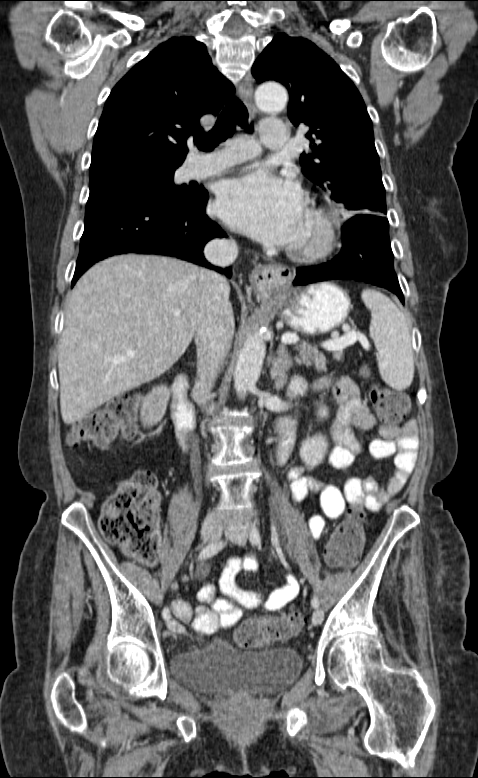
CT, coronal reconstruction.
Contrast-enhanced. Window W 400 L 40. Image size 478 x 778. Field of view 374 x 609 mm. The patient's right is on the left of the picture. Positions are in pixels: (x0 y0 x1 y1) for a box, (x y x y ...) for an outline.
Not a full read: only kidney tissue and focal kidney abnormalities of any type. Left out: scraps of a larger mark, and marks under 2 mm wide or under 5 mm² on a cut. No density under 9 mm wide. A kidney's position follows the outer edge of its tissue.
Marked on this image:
Right kidney tissue: outline (156 387 167 387 165 390 167 392 170 392 170 399 166 406 165 413 161 420 156 425 147 425 143 422 140 416 141 404 143 401 143 397). Left kidney tissue: outline (314 437 317 437 319 439 327 439 328 446 326 451 326 455 323 460 319 463 305 462 300 458 300 446 306 439 312 439).
No focal abnormality is marked in either kidney on this image.